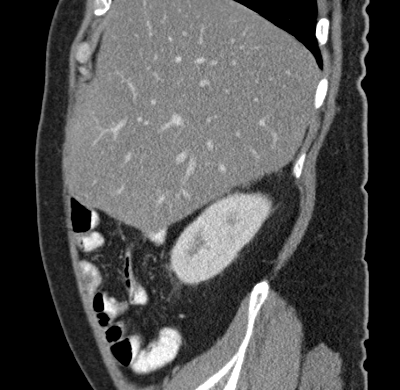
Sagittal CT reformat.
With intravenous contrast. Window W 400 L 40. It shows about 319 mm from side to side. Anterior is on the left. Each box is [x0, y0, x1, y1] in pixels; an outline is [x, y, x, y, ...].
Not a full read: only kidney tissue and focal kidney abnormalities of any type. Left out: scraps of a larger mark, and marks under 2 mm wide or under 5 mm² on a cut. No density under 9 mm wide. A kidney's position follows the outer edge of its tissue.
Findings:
Right kidney tissue: outline [236, 194, 260, 194, 264, 196, 269, 201, 270, 204, 267, 217, 263, 221, 252, 239, 240, 250, 233, 261, 223, 271, 207, 280, 195, 284, 187, 284, 182, 282, 176, 276, 171, 268, 171, 252, 180, 235, 210, 205, 228, 196].
The right kidney shows no marked focal abnormality here.